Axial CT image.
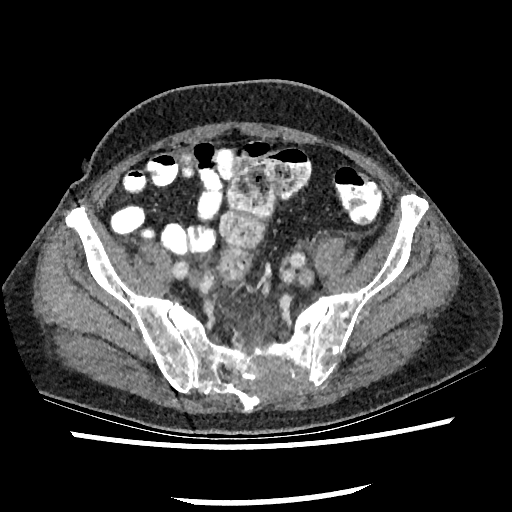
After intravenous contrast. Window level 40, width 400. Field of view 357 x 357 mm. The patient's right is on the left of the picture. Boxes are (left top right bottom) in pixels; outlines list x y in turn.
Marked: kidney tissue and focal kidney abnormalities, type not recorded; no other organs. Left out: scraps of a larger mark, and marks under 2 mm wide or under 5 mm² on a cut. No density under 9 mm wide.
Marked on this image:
This slice is roughly 4 cm below the level of the kidneys and shows no kidney.